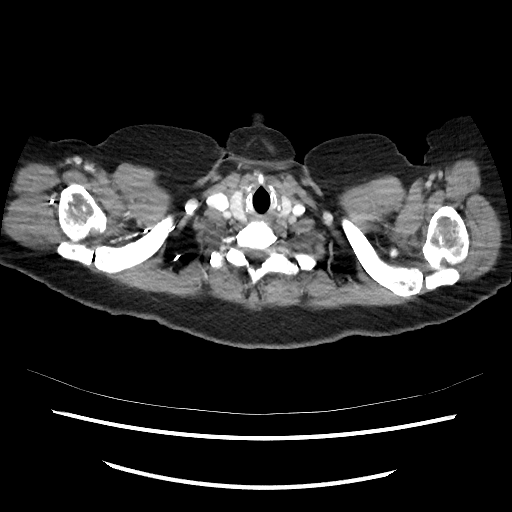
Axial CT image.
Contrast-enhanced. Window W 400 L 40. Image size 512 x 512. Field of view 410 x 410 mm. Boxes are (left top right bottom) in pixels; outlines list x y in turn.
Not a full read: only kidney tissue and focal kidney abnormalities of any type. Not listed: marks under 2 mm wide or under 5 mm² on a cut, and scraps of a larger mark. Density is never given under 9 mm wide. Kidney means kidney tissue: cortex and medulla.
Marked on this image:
This slice is about 26 cm above the level of the kidneys and shows no kidney.